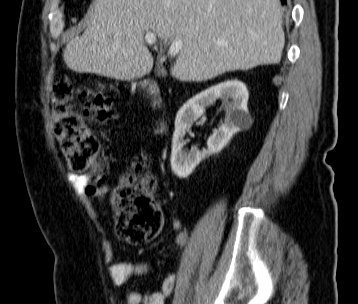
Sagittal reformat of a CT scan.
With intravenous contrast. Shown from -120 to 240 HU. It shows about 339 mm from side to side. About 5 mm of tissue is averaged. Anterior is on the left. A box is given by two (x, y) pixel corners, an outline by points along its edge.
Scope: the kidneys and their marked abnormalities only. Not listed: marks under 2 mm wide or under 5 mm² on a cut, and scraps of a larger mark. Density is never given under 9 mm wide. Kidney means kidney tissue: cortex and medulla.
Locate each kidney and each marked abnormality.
Right kidney tissue: outline (231, 78) (239, 79) (246, 85) (248, 91) (248, 112) (240, 108) (234, 108) (227, 110) (227, 104) (225, 100) (223, 98) (218, 98) (184, 131) (184, 147) (188, 150) (189, 150) (192, 147) (200, 151) (205, 149) (207, 147) (207, 142) (213, 131) (225, 119) (240, 130) (232, 138) (221, 152) (213, 155) (208, 155) (194, 169) (189, 177) (177, 177) (172, 170) (171, 152) (175, 131) (175, 119) (178, 111) (189, 98) (202, 92) (210, 86) (224, 82) (227, 79).
28 by 19 mm focal abnormality of the right kidney, posterior part, at (225, 107)-(255, 132); average density 15 HU, darker than the nearby kidney tissue (about 80 HU).